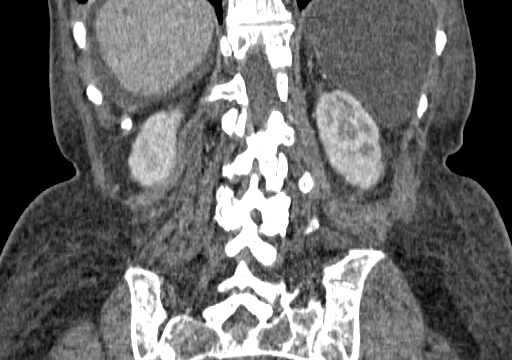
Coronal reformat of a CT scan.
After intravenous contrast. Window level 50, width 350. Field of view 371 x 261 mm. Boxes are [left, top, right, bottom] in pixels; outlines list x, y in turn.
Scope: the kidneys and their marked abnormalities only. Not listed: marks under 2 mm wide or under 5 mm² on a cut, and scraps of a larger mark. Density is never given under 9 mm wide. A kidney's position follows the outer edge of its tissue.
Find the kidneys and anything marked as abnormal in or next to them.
Right kidney tissue: outline [174, 107, 180, 107, 184, 114, 184, 118, 179, 124, 177, 130, 178, 164, 177, 170, 174, 174, 174, 179, 167, 189, 161, 193, 159, 189, 146, 189, 139, 185, 135, 180, 131, 180, 130, 170, 128, 168, 128, 157, 130, 155, 132, 143, 134, 139, 137, 137, 146, 118, 150, 114, 154, 113, 159, 109, 172, 109]. Left kidney tissue: outline [328, 91, 341, 91, 343, 93, 347, 93, 358, 103, 361, 104, 369, 117, 371, 118, 379, 137, 380, 156, 384, 175, 379, 182, 375, 184, 354, 184, 346, 180, 335, 170, 324, 149, 318, 120, 319, 106, 324, 94].
No focal abnormality is marked in either kidney on this image.